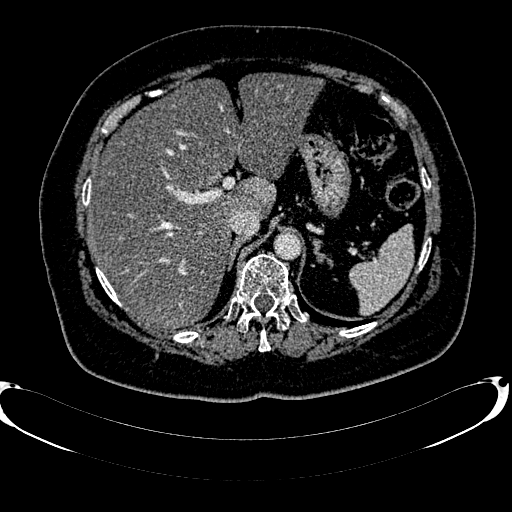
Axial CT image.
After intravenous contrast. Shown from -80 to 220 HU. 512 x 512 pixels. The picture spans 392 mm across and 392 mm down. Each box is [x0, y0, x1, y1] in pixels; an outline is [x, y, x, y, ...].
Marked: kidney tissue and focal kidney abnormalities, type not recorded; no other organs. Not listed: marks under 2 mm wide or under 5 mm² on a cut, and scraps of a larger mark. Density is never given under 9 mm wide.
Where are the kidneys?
This slice is less than 3 cm above the level of the kidneys and shows no kidney.
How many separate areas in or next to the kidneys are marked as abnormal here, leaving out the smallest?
None.